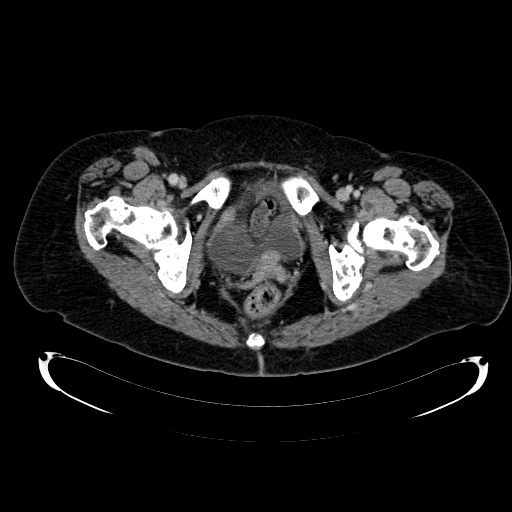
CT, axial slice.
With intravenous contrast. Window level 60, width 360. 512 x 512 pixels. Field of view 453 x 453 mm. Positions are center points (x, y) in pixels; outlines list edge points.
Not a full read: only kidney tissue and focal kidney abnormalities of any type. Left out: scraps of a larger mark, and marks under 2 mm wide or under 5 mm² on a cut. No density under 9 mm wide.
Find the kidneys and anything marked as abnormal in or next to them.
The slice lies below the level of the kidneys, by about 17 cm; no kidney tissue is cut.